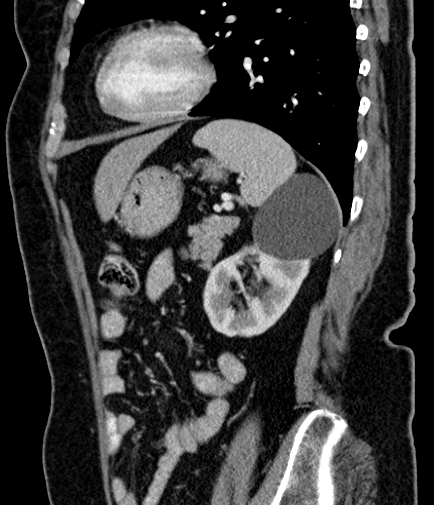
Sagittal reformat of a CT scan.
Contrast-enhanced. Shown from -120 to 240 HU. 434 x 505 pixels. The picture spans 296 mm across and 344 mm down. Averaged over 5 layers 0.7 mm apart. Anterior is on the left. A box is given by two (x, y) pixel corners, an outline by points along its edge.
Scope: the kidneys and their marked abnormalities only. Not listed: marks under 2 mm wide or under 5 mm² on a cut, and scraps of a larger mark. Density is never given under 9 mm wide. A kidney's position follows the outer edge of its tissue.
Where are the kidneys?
Left kidney tissue: outline (254, 238) (265, 253) (281, 260) (311, 259) (310, 268) (306, 274) (301, 287) (289, 307) (274, 325) (263, 333) (256, 336) (243, 337) (239, 335) (234, 337) (226, 337) (217, 332) (213, 328) (205, 311) (203, 300) (205, 286) (209, 275) (218, 263) (238, 253) (243, 253) (243, 261) (242, 263) (238, 264) (236, 270) (236, 279) (230, 284) (230, 288) (233, 292) (232, 306) (238, 312) (241, 312) (248, 308) (249, 296) (251, 293) (258, 292) (259, 296) (261, 297) (269, 287) (269, 284) (265, 280) (259, 278) (260, 260) (253, 254) (248, 254) (248, 245) (253, 242).
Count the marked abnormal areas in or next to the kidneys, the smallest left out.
One.
Abnormality of the left kidney, 63 mm, outline (296, 173) (315, 175) (327, 186) (337, 205) (339, 213) (339, 229) (337, 236) (331, 245) (317, 257) (296, 261) (279, 260) (262, 251) (254, 238) (253, 223) (255, 216) (264, 202) (278, 187) (288, 180) (293, 174); mean about 10 HU, close to water in density.